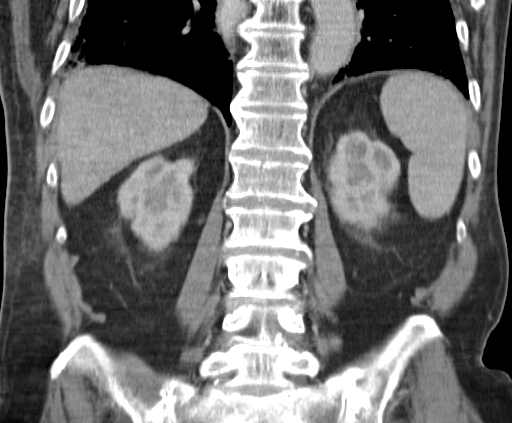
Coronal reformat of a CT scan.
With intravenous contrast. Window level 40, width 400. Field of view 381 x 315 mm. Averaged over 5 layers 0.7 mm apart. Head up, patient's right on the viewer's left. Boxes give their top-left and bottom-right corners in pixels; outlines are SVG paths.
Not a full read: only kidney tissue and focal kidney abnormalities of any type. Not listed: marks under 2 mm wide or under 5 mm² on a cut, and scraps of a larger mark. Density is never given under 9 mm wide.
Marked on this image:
Right kidney tissue: outline M155 155H162L169 161H174L183 158L190 159L194 164L190 178V186L193 191V200L188 219L184 223L180 235L176 240L159 252H154L148 246H142L137 235L132 229L131 222L119 215L118 195V190L122 184L135 172L138 165L143 160Z. Left kidney tissue: outline M357 129L368 135L372 141H382L388 145L396 155L400 168L399 178L387 195V198L389 200L388 213L377 221L376 227L373 229H365L360 226H352L348 224L340 219L333 207L334 193L332 191V181L329 170L330 161L335 153L336 146L340 137L342 135L353 133Z.